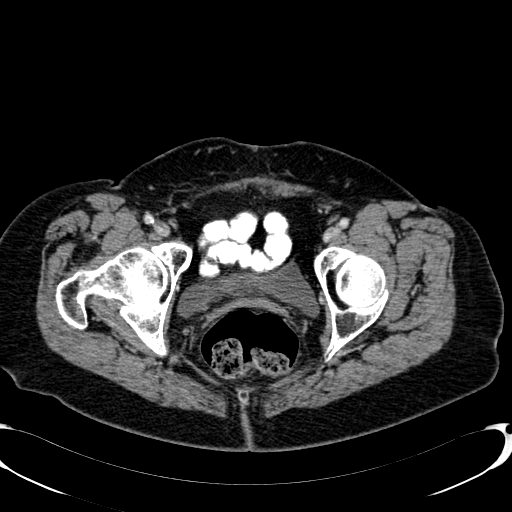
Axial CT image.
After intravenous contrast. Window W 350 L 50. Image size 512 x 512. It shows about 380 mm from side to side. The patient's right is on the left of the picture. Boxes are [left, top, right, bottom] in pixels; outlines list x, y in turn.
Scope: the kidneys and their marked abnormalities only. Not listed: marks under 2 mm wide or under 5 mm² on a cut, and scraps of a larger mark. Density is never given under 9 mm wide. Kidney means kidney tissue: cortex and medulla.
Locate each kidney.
This slice is roughly 15 cm below the level of the kidneys and shows no kidney.
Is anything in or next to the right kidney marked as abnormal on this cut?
No.
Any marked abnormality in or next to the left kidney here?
No.